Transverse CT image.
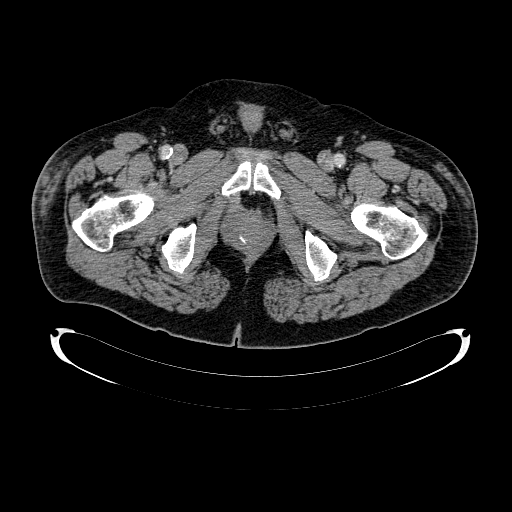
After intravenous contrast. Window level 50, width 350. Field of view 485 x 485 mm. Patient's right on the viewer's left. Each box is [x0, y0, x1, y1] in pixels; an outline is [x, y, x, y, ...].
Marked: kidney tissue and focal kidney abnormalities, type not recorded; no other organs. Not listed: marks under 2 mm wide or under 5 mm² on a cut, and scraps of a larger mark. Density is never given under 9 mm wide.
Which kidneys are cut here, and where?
No kidney is on this slice, which lies about 19 cm below the level of the kidneys.
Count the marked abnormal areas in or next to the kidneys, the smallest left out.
None.